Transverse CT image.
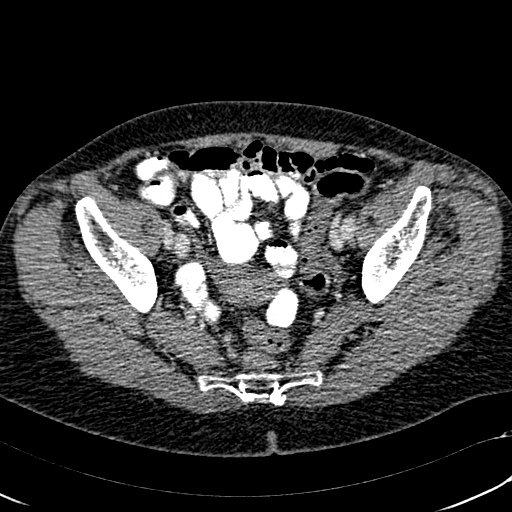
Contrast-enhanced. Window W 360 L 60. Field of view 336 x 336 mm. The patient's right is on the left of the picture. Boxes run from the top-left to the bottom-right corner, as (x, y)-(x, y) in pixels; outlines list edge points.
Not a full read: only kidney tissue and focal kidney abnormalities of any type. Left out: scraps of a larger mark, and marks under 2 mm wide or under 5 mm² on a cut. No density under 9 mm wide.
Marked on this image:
This slice is about 12 cm below the level of the kidneys and shows no kidney.